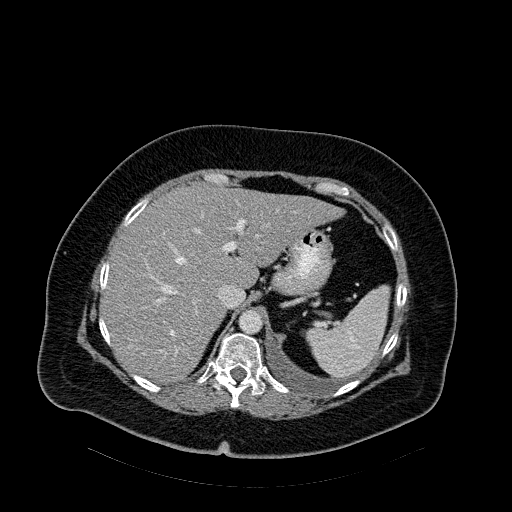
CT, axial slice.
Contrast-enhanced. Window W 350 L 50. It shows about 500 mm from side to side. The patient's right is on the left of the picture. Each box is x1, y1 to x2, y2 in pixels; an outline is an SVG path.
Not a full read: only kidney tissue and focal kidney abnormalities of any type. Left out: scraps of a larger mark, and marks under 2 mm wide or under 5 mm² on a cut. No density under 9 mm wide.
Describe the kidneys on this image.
No kidney is on this slice, which lies less than 3 cm above the level of the kidneys.